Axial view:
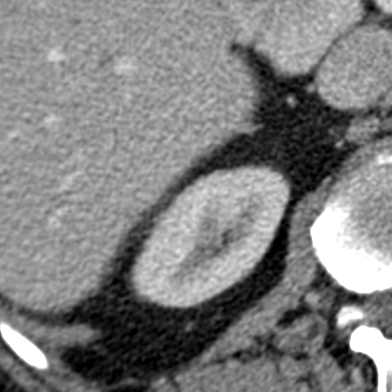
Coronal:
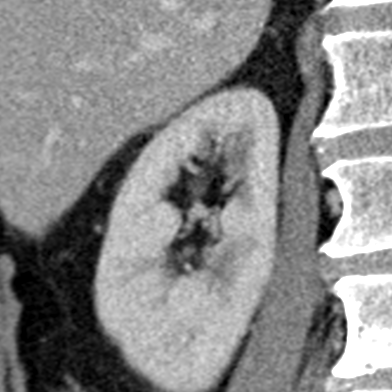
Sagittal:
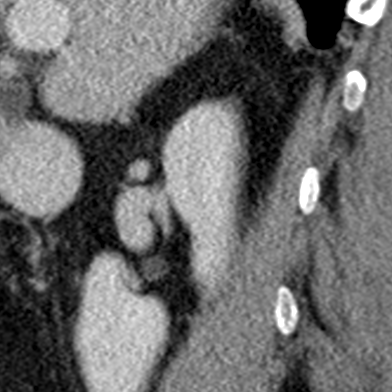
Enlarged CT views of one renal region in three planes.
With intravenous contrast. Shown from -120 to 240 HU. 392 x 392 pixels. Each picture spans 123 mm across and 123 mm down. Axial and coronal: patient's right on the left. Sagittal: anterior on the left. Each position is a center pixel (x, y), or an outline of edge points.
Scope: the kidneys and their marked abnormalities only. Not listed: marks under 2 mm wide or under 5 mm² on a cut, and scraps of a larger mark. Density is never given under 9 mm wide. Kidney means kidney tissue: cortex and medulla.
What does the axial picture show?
Right kidney tissue: outline (245, 166) (260, 166) (274, 170) (283, 181) (286, 181) (289, 193) (289, 205) (283, 212) (282, 221) (277, 226) (272, 243) (256, 266) (246, 276) (215, 293) (209, 300) (186, 307) (167, 307) (139, 290) (135, 283) (135, 262) (141, 251) (155, 236) (165, 212) (171, 205) (192, 183) (214, 170) (231, 171); the slice crosses its upper pole.
No focal abnormality is marked in the right kidney on this image.
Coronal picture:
Right kidney tissue: outline (237, 87) (253, 88) (264, 92) (270, 101) (279, 125) (280, 139) (277, 150) (277, 170) (280, 177) (277, 209) (278, 247) (273, 259) (273, 274) (264, 296) (255, 311) (251, 326) (217, 382) (202, 391) (173, 391) (158, 386) (142, 376) (121, 354) (109, 336) (97, 312) (96, 271) (98, 261) (103, 248) (105, 233) (115, 198) (122, 182) (159, 134) (165, 127) (201, 100).
No abnormality is recorded in the right kidney on this cut.
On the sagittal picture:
Right kidney tissue: in two parts, outline (105, 255) (115, 255) (128, 264) (125, 275) (148, 298) (158, 303) (166, 319) (163, 328) (163, 353) (148, 377) (142, 391) (88, 391) (84, 375) (75, 355) (77, 306) (86, 273) (97, 259) and outline (201, 104) (225, 106) (243, 123) (244, 128) (243, 145) (237, 154) (237, 168) (240, 173) (241, 185) (234, 211) (232, 244) (225, 260) (225, 275) (219, 285) (209, 293) (200, 290) (191, 275) (188, 266) (192, 252) (191, 236) (182, 215) (168, 196) (166, 174) (163, 167) (163, 147) (167, 136) (189, 112).
No focal abnormality is marked in the right kidney on this image.